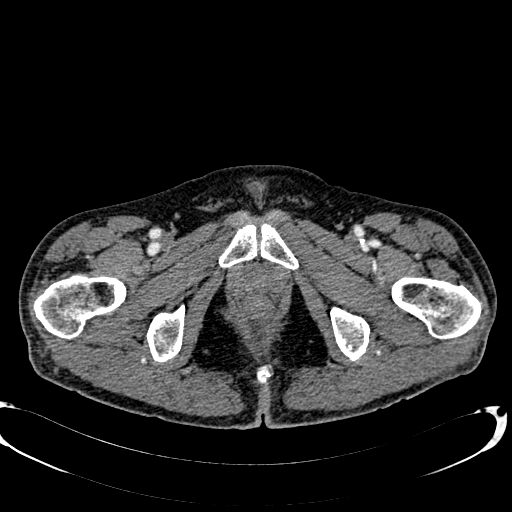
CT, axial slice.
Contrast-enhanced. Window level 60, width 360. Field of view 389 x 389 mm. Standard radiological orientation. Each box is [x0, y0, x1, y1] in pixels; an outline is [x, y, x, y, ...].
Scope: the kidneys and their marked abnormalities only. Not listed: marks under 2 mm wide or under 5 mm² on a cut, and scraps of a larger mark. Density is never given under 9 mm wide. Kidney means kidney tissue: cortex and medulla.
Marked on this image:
This slice is about 20 cm below the level of the kidney and shows no kidney.